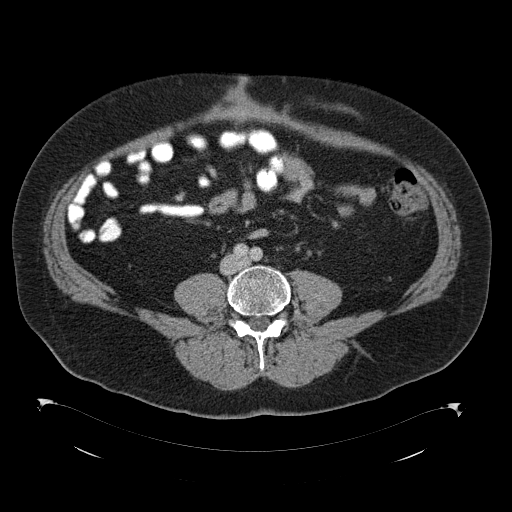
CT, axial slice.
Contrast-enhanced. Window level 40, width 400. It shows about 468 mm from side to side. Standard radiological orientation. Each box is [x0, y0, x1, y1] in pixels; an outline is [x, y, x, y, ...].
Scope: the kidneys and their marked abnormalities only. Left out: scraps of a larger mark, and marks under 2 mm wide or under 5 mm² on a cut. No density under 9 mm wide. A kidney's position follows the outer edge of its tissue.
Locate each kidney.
The slice lies below the level of the kidneys, by about 4 cm; no kidney tissue is cut.
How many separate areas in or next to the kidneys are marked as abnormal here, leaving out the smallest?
None.